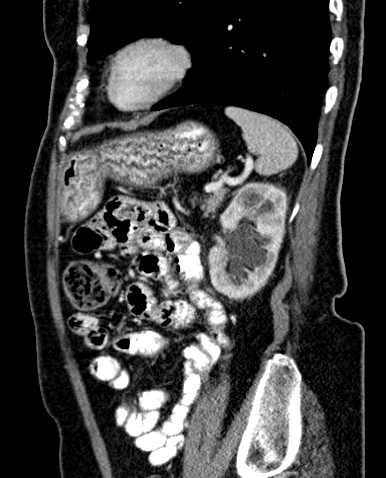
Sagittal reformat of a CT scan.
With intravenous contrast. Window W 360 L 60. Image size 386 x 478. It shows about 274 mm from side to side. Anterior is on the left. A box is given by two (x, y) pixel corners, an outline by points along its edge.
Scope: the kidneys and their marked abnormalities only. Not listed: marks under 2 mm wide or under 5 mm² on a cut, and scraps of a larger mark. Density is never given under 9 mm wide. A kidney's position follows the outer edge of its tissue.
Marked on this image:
Left kidney tissue: (206, 181)-(290, 302).
No focal abnormality is marked in the left kidney on this image.